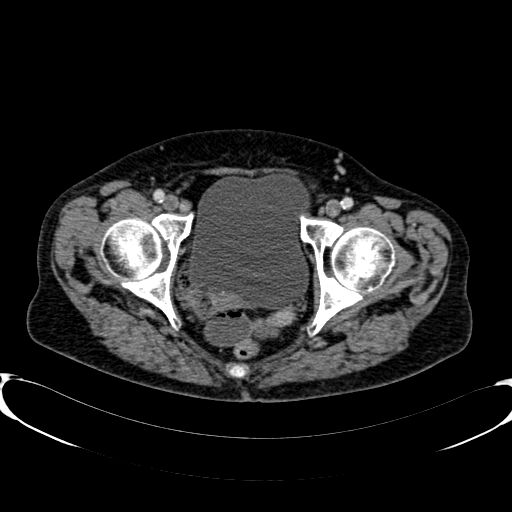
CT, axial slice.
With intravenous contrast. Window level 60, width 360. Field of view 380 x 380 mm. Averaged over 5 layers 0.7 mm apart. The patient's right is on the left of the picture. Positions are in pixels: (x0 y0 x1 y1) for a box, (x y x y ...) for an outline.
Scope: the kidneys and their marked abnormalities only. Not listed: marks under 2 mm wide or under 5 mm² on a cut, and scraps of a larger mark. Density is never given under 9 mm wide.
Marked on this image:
This slice is about 13 cm below the level of the kidney and shows no kidney.